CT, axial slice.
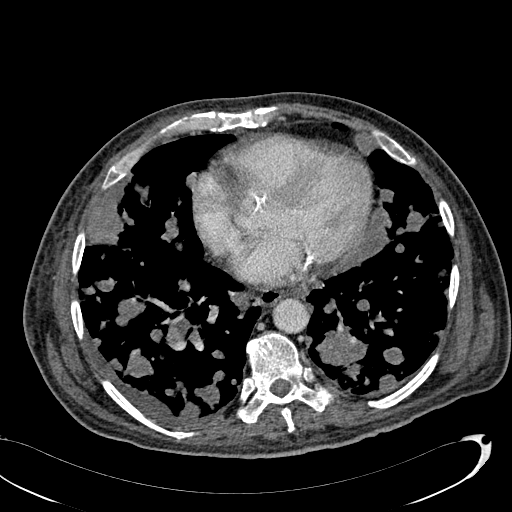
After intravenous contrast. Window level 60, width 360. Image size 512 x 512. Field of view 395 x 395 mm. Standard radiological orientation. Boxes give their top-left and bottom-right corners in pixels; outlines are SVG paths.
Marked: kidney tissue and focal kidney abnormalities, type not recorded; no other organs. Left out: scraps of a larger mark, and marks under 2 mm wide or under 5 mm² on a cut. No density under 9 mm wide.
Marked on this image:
The slice lies above the level of the kidneys, by roughly 8 cm; no kidney tissue is cut.